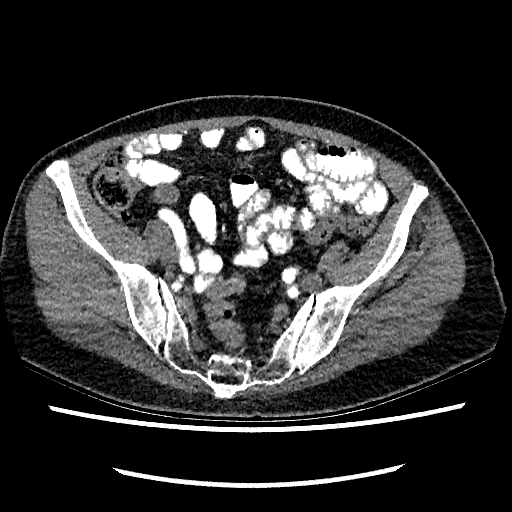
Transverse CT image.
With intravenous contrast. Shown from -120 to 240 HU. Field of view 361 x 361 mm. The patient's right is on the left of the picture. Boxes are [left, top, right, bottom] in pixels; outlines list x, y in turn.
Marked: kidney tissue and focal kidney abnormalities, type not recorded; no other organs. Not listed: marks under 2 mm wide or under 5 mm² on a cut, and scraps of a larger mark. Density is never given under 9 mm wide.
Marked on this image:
No kidney is on this slice, which lies about 6 cm below the level of the kidneys.